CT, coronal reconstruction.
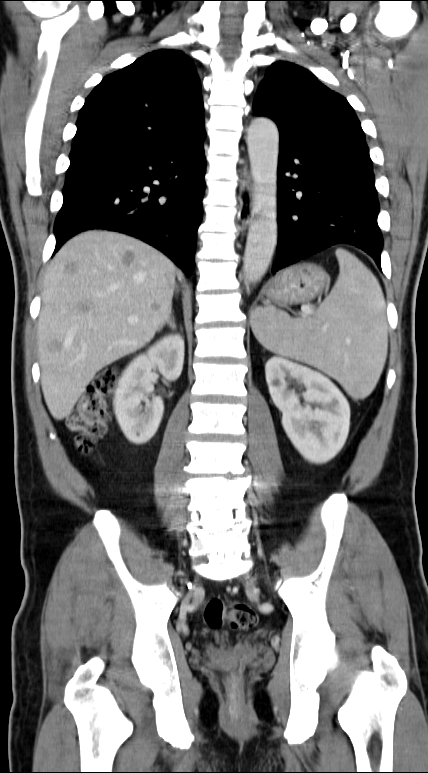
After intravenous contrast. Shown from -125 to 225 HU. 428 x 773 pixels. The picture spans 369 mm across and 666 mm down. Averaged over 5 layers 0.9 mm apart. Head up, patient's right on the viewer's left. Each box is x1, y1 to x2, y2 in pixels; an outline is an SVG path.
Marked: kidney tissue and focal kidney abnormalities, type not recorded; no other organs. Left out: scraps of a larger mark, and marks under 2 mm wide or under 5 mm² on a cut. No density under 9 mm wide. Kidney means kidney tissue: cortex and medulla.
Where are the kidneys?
The right renal parenchyma is at x1=112 y1=333 x2=186 y2=447. Left kidney tissue: x1=263 y1=355 x2=353 y2=466.
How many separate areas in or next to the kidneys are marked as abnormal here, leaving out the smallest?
One.
9 x 7 mm focal lesion of the left kidney, medial upper pole, at x1=270 y1=378 x2=283 y2=388.
No focal abnormality is marked in the right kidney on this image.